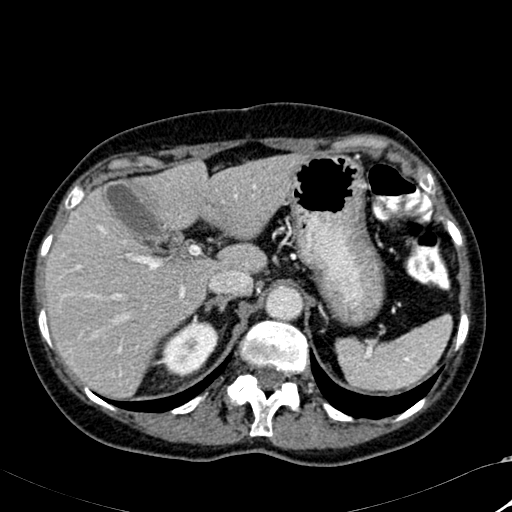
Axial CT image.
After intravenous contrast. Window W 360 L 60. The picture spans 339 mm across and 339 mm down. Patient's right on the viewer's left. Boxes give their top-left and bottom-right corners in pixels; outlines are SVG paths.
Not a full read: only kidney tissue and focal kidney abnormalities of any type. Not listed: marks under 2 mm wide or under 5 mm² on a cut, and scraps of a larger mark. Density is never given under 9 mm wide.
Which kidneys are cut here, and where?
Right kidney tissue: x1=161 y1=320 x2=219 y2=377, at the level of its upper third. No left kidney on this image.
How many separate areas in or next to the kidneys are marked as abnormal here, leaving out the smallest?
None.
The right kidney shows no marked focal lesion here.